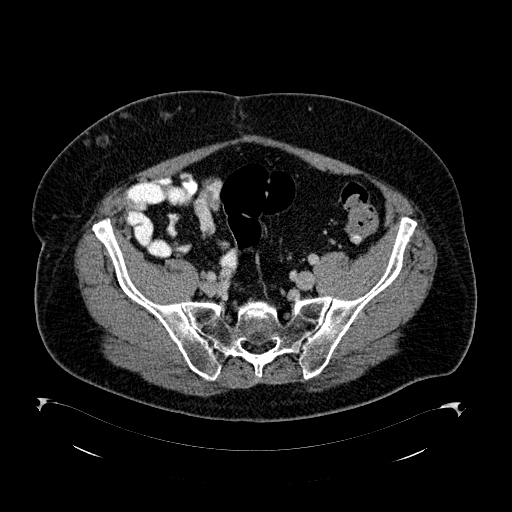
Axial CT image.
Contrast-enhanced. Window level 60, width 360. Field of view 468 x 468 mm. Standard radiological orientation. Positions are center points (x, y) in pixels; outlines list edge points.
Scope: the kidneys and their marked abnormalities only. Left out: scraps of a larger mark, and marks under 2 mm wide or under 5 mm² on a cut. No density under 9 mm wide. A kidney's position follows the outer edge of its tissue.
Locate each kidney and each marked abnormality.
The slice lies below the level of the kidneys, by about 12 cm; no kidney tissue is cut.